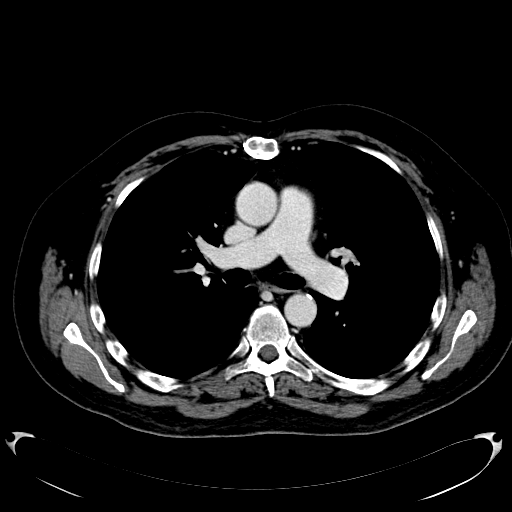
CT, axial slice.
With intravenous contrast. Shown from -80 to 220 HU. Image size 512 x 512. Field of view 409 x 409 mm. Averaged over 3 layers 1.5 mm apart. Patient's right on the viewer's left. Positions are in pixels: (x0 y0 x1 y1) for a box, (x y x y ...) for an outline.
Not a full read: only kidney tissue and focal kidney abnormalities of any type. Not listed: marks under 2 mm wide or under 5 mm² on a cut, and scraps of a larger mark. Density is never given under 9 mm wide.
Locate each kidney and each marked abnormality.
No kidney is on this slice, which lies about 14 cm above the level of the kidneys.